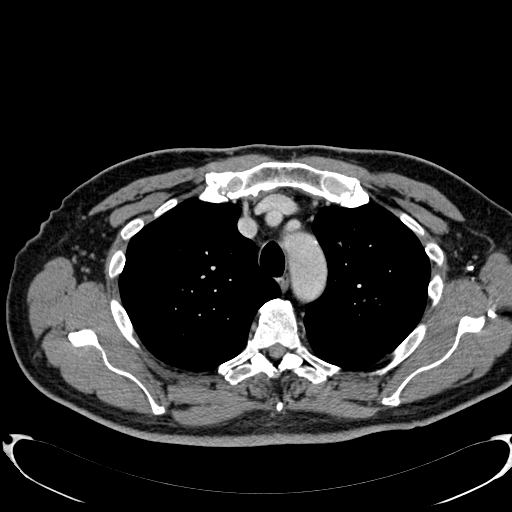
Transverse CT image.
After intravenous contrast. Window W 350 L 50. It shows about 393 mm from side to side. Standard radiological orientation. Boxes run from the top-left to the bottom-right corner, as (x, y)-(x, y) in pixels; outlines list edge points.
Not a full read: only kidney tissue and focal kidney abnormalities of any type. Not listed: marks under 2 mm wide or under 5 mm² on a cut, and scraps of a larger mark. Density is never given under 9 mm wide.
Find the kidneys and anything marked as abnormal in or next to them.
This slice is roughly 23 cm above the level of the kidneys and shows no kidney.